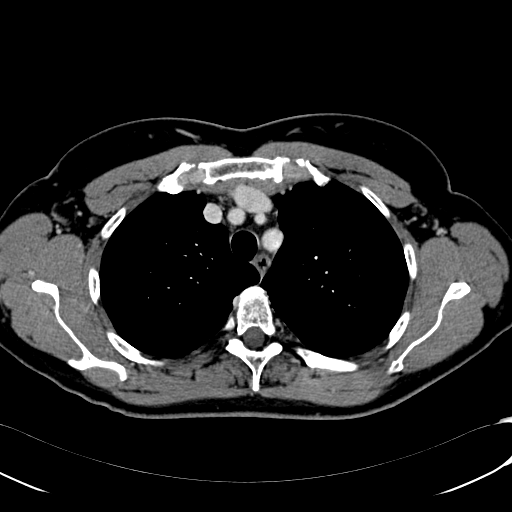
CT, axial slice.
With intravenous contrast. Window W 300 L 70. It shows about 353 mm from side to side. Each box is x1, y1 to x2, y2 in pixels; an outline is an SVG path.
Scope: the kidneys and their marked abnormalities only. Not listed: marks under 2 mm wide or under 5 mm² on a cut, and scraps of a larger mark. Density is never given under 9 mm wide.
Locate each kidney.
No kidney is on this slice, which lies roughly 21 cm above the level of the kidneys.
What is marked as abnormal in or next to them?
None.